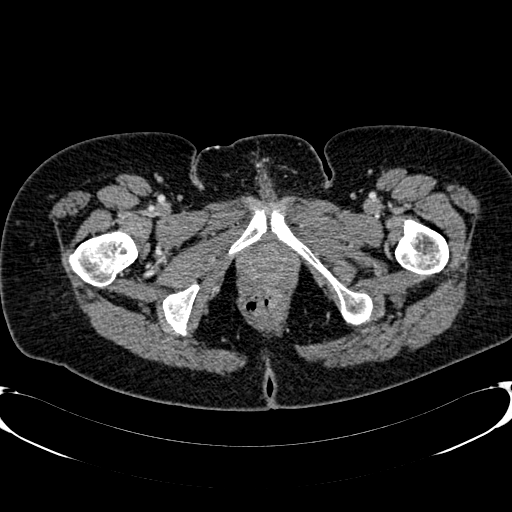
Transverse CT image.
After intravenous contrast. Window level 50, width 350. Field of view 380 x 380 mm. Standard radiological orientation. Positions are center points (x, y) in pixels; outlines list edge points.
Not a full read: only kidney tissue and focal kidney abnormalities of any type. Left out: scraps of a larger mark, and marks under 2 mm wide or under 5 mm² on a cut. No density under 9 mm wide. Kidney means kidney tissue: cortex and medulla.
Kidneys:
No kidney is on this slice, which lies roughly 19 cm below the level of the kidney.